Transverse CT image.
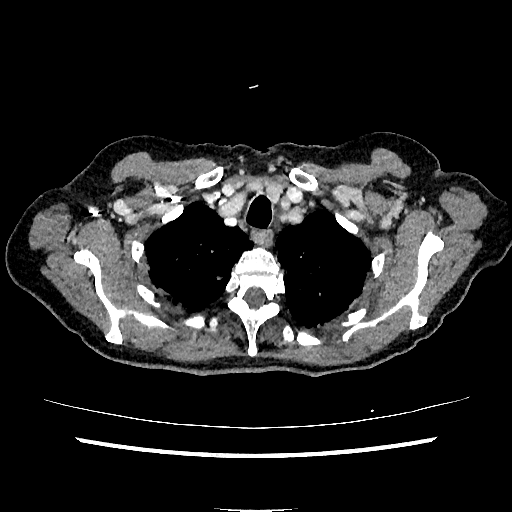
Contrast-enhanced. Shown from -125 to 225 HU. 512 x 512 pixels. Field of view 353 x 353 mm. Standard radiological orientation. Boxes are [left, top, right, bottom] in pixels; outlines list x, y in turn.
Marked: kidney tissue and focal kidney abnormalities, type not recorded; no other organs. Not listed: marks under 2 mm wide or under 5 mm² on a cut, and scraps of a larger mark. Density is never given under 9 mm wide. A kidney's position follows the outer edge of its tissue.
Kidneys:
No kidney is on this slice, which lies about 22 cm above the level of the kidneys.